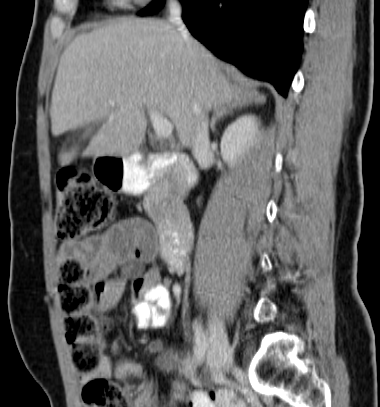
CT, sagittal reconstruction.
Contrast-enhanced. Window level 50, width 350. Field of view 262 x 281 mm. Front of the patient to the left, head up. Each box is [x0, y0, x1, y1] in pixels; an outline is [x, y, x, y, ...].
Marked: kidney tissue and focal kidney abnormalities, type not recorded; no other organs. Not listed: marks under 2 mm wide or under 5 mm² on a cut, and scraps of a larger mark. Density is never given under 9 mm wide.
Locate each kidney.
Right kidney tissue: outline [247, 115, 254, 117, 260, 123, 260, 133, 256, 141, 252, 144, 251, 147, 243, 152, 239, 159, 233, 163, 227, 162, 223, 158, 221, 149, 224, 134, 232, 123].
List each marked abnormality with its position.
The right kidney shows no marked focal abnormality here.